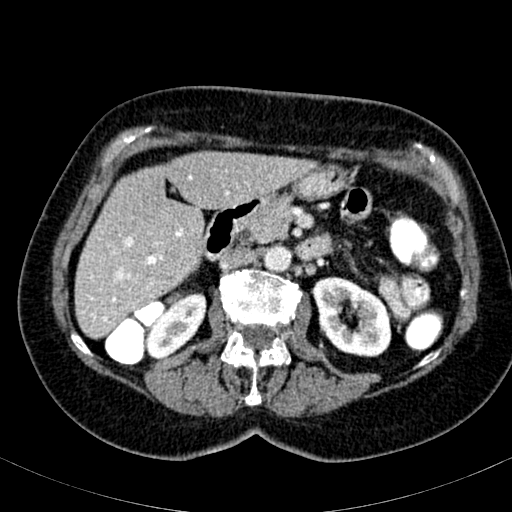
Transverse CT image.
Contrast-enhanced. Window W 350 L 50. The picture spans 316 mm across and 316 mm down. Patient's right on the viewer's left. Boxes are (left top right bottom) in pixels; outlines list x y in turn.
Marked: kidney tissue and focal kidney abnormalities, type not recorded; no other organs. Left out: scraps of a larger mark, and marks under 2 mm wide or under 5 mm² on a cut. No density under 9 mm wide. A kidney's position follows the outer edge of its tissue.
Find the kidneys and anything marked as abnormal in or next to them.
Right kidney tissue: outline (193 293 201 293 203 295 204 299 206 300 206 313 204 314 203 321 199 325 193 337 185 345 182 345 177 352 171 353 169 356 166 356 165 358 152 358 146 350 146 340 149 334 151 333 152 327 156 325 159 319 164 317 165 313 168 313 170 309 174 308 181 300 184 300 186 297 189 297), at the level of its lower pole. Left kidney tissue: outline (331 277 339 277 340 279 350 280 351 282 363 288 367 292 373 293 374 296 378 298 384 305 387 311 387 317 389 318 389 326 391 331 391 340 384 352 376 356 355 355 354 353 343 352 338 347 335 347 332 341 327 337 326 333 324 332 321 326 321 319 319 318 319 309 316 305 316 301 314 300 313 289 314 285 317 284 319 280 330 279).
No focal abnormality is marked in either kidney on this image.